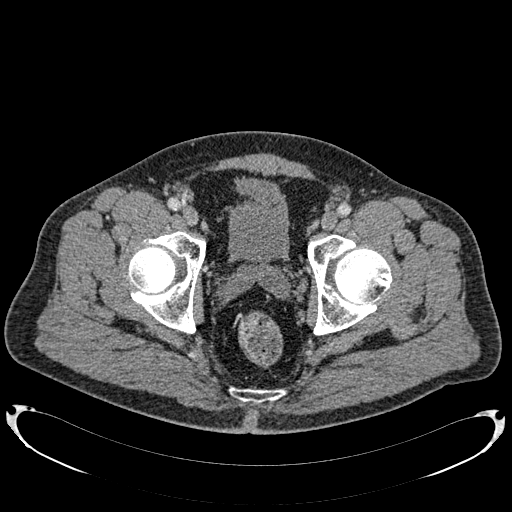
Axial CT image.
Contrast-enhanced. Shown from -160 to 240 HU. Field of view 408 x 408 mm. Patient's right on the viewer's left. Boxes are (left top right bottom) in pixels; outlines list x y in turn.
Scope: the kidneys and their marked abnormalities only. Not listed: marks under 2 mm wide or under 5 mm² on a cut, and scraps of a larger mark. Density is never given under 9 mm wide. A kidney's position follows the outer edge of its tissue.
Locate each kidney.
This slice is roughly 13 cm below the level of the kidneys and shows no kidney.
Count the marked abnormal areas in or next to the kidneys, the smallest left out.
None.